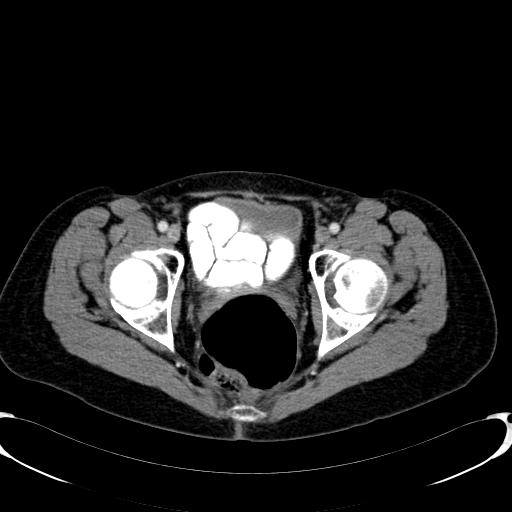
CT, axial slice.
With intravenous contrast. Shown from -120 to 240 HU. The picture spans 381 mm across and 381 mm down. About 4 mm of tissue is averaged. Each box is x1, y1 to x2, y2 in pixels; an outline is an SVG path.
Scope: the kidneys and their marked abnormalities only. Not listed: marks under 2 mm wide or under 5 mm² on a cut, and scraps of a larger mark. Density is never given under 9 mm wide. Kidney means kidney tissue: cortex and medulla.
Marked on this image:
The slice lies below the level of the kidneys, by about 17 cm; no kidney tissue is cut.